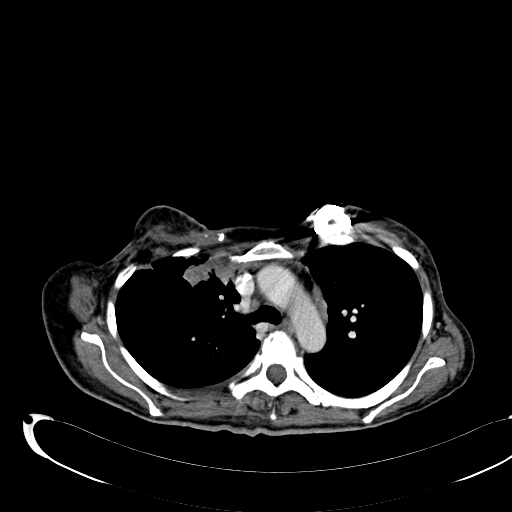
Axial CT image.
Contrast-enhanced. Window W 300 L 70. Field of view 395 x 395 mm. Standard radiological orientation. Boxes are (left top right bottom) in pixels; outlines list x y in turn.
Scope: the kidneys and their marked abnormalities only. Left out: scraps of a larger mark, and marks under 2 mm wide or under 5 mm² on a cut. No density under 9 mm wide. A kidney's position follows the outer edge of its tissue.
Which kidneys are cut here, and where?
The slice lies above the level of the kidneys, by roughly 15 cm; no kidney tissue is cut.
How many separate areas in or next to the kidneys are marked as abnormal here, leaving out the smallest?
None.